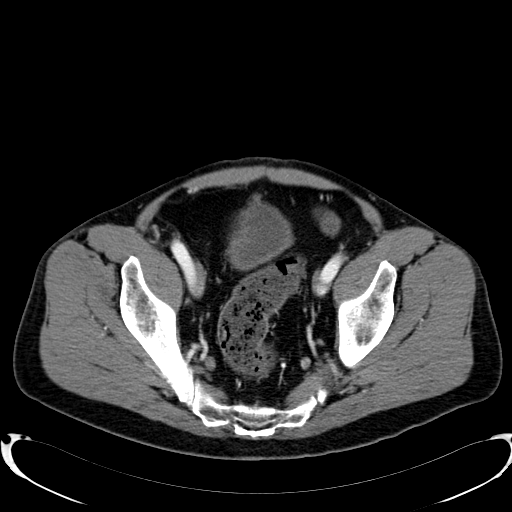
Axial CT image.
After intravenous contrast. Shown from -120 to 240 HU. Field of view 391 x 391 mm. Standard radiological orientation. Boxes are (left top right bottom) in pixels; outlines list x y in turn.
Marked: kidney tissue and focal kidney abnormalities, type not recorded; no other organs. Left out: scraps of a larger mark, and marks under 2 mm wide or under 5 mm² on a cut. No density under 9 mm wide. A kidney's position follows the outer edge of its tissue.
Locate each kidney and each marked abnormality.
No kidney is on this slice, which lies roughly 12 cm below the level of the kidney.